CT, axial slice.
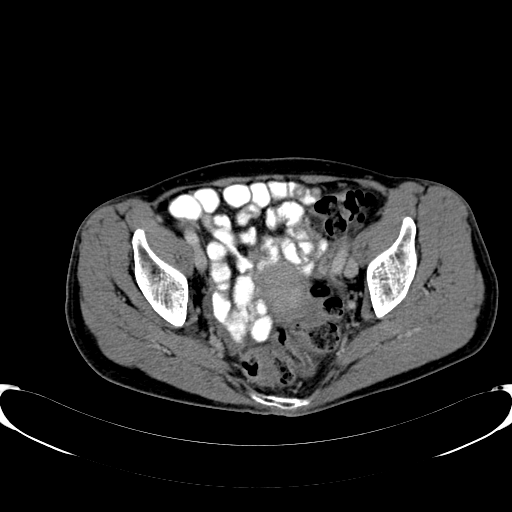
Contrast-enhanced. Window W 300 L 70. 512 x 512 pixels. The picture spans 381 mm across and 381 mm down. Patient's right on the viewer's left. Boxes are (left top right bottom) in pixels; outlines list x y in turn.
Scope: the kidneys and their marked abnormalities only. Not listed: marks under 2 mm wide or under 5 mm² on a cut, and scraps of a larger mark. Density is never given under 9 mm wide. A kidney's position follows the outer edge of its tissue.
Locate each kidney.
This slice is about 10 cm below the level of the kidneys and shows no kidney.
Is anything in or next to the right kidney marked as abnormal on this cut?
No.
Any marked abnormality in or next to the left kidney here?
No.